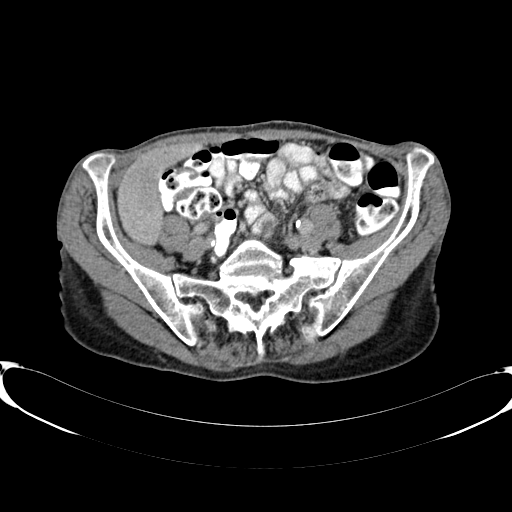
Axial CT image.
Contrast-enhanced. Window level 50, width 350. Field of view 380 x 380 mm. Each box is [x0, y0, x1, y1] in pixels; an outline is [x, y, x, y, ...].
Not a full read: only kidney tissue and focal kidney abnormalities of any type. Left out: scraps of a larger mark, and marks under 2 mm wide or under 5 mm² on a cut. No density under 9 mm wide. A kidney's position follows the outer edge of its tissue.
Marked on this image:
No kidney is on this slice, which lies roughly 6 cm below the level of the kidneys.